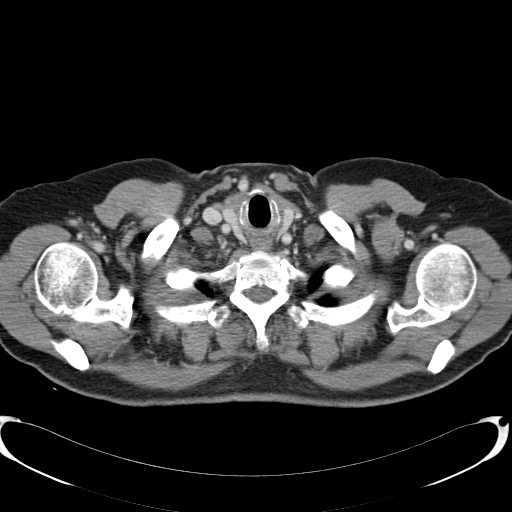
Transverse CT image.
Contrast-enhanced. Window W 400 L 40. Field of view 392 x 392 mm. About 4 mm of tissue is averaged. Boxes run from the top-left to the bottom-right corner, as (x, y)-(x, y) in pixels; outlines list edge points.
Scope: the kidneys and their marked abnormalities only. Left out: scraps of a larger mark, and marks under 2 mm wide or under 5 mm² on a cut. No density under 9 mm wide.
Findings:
This slice is roughly 27 cm above the level of the kidneys and shows no kidney.